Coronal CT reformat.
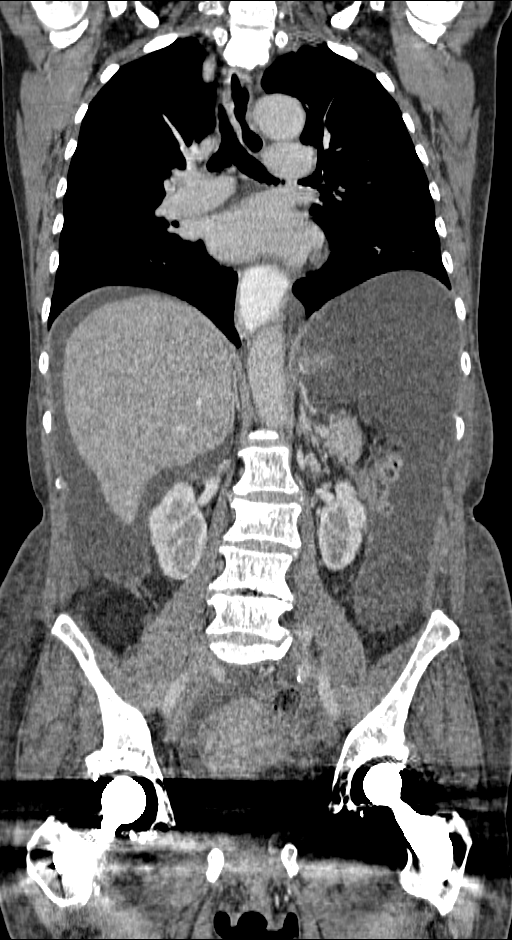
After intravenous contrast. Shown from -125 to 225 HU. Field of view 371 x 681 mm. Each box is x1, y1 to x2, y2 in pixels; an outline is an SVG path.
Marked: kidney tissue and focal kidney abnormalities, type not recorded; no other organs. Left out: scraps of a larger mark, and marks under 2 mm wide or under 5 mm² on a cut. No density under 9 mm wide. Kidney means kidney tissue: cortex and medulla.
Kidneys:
Right kidney tissue: x1=146 y1=480 x2=209 y2=584. Left kidney x1=316 y1=480 x2=367 y2=573.
No focal abnormality is marked in either kidney on this image.